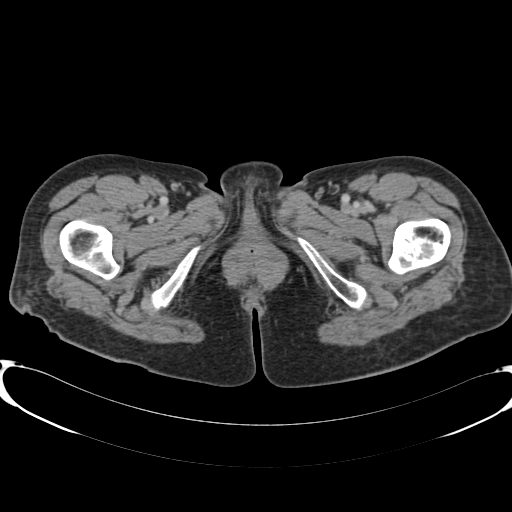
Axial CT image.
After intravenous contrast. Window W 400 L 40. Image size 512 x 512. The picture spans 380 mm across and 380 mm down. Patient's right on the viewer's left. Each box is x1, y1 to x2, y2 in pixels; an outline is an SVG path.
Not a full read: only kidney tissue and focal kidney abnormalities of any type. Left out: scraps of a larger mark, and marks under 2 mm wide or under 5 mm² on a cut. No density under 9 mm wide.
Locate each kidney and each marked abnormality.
The slice lies below the level of the kidneys, by roughly 21 cm; no kidney tissue is cut.